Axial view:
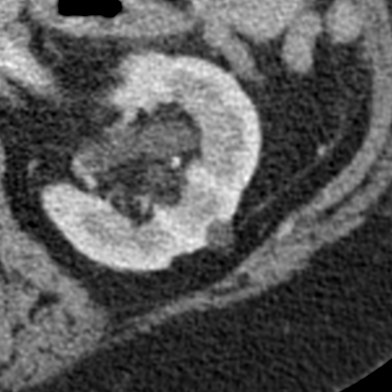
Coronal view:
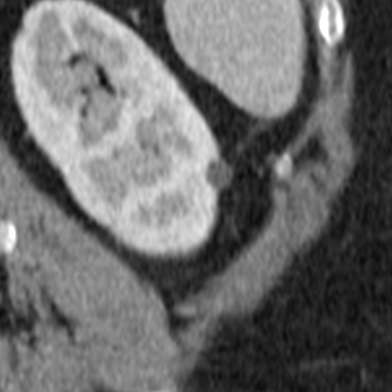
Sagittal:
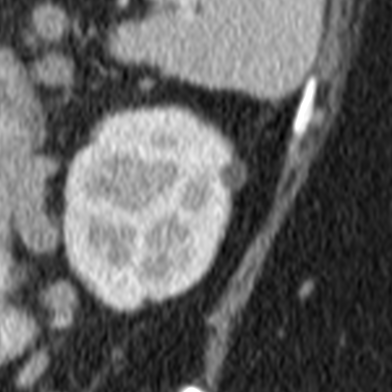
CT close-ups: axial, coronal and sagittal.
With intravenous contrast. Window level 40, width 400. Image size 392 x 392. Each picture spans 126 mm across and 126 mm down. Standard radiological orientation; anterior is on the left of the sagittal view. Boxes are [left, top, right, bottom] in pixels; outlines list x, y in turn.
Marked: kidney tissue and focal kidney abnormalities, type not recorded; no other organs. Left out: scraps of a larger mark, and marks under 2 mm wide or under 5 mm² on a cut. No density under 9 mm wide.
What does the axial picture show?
Left kidney tissue: outline [136, 53, 158, 53, 171, 58, 202, 58, 206, 61, 210, 61, 213, 66, 218, 66, 223, 71, 231, 74, 237, 80, 240, 88, 250, 96, 258, 112, 258, 124, 263, 127, 263, 148, 258, 151, 258, 164, 250, 177, 247, 188, 242, 191, 242, 196, 237, 203, 237, 211, 232, 221, 218, 220, 212, 223, 208, 227, 205, 248, 190, 254, 177, 256, 169, 266, 160, 267, 158, 269, 123, 269, 94, 261, 91, 256, 78, 251, 70, 240, 62, 235, 57, 224, 49, 219, 44, 206, 44, 189, 56, 183, 63, 183, 80, 191, 85, 191, 87, 196, 106, 199, 114, 207, 116, 212, 121, 212, 126, 217, 137, 222, 144, 222, 151, 220, 156, 215, 159, 207, 175, 204, 177, 200, 182, 197, 182, 192, 185, 189, 185, 168, 190, 161, 200, 153, 203, 147, 203, 133, 197, 119, 193, 118, 190, 112, 181, 103, 151, 102, 151, 99, 147, 95, 133, 94, 125, 84, 120, 84, 119, 78, 114, 74, 115, 66, 117, 66, 125, 56, 134, 55], cut through its interpolar region.
Marked area at the sinus of the left kidney, outline [143, 121, 150, 121, 158, 126, 167, 121, 182, 121, 187, 126, 185, 140, 171, 152, 165, 152, 160, 147, 156, 149, 156, 153, 166, 160, 172, 172, 172, 181, 166, 188, 154, 188, 136, 168, 132, 158, 128, 155, 122, 159, 122, 167, 113, 173, 105, 173, 99, 170, 94, 162, 93, 158, 96, 150, 112, 134, 118, 131, 133, 131, 138, 124]; lesion or part of the collecting system, not told apart; average density 5 HU, hypodense to the adjacent parenchyma (95 HU).
10 mm focal abnormality of the left kidney, posterolateral part, at [204, 218, 234, 250].
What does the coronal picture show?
Left kidney tissue: [8, 0, 225, 258].
10 mm focal abnormality of the left kidney, lateral part, at [205, 157, 234, 191].
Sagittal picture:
Left kidney tissue: [61, 103, 239, 316].
The left kidney has a focal abnormality of 10 mm, posterior part, at [218, 157, 250, 191].
Axial [204, 218, 234, 250], coronal [205, 157, 234, 191] and sagittal [218, 157, 250, 191] show the same focal abnormality: left kidney, posterolateral interpolar region, 8 mm wide, 9 mm deep and 10 mm tall on these cuts.